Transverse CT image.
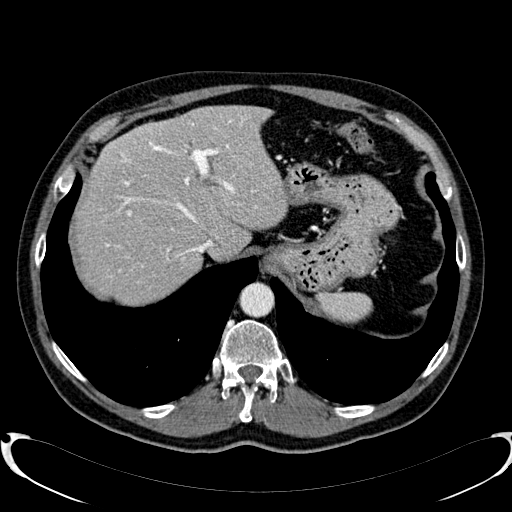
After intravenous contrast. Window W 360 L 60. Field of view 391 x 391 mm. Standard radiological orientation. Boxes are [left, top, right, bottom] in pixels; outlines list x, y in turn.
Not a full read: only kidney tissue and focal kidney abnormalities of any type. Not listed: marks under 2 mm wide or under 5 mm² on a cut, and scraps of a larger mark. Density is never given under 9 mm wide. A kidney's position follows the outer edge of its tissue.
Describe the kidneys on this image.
The slice lies above the level of the kidney, by roughly 5 cm; no kidney tissue is cut.